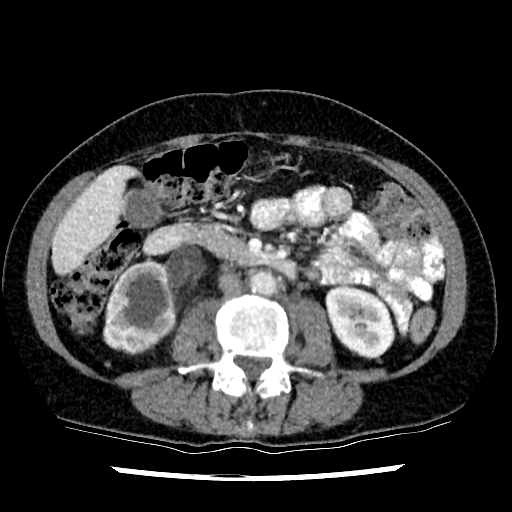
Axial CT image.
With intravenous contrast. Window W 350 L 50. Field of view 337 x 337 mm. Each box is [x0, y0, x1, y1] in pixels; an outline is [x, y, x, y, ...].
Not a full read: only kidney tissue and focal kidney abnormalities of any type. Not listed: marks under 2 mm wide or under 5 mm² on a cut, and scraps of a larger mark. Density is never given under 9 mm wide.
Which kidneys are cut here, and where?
Right kidney [103, 259, 177, 356]. The left renal parenchyma is at [325, 285, 397, 361], at the level of its lower third.
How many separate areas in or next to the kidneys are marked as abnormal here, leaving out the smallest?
None.
No focal abnormality is marked in either kidney on this image.